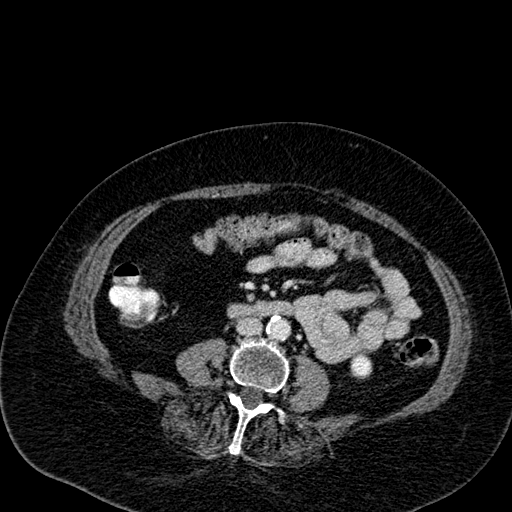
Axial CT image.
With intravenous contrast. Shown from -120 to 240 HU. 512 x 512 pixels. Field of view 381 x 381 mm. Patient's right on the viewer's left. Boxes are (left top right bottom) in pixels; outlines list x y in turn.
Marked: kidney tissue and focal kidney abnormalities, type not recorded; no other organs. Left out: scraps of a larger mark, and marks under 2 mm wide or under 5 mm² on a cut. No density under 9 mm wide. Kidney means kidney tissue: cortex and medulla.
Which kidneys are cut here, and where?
The right kidney ends at about this level. Left kidney tissue: (350 353 373 380); the slice crosses its lower pole.
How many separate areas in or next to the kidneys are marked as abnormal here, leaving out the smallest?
None.
The left kidney shows no marked lesion here.